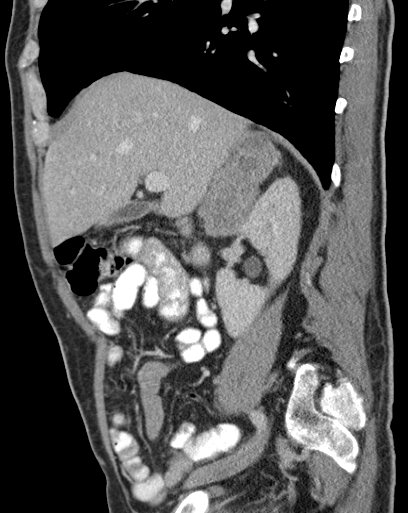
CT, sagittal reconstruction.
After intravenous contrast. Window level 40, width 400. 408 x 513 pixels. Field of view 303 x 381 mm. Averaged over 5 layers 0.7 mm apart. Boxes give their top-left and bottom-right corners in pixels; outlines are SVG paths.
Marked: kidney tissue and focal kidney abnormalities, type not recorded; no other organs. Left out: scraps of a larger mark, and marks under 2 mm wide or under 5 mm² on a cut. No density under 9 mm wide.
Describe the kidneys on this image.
Right kidney tissue: in two parts, outline M225 269L233 270L236 274V278L238 281L247 280L251 284L265 288L268 291V297L261 309L244 331L237 336H233L231 334L224 323L219 299L214 288L217 276L221 271Z and outline M284 178L292 179L296 184V188L300 195L299 206L301 217L299 221L297 234L295 258L291 270L283 279H273L269 270L268 255L266 251L263 248L252 244L246 237H244L241 234L245 222L252 214L258 201L277 180Z.
No abnormality is recorded in the right kidney on this cut.